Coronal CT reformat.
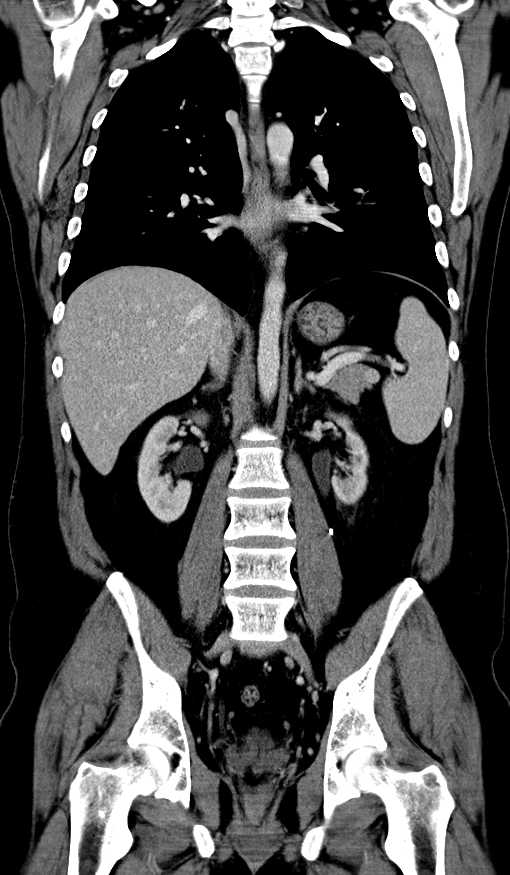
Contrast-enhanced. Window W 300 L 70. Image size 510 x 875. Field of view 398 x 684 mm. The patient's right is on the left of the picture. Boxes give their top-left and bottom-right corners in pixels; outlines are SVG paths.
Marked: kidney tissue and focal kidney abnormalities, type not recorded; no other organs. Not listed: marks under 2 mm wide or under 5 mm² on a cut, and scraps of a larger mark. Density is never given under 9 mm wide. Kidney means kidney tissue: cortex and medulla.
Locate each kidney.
Right kidney tissue: in two parts, outline M167 416L176 417L178 419V424L176 432L168 441L167 450L159 462V473L163 478L170 482L171 489L174 488L178 482L182 480H188L191 484L190 498L184 513L177 520L171 523H164L155 517L141 495L138 482L139 458L145 439L153 426L162 418Z and x1=193 y1=411 x2=209 y2=426. The left renal parenchyma is at x1=326 y1=411 x2=371 y2=507.
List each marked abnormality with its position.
No focal abnormality is marked in either kidney on this image.